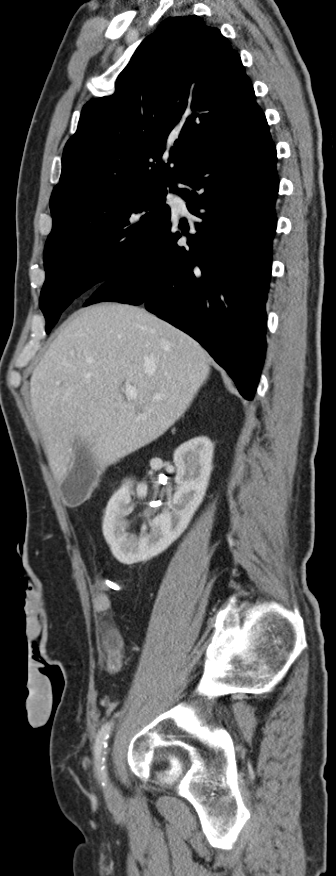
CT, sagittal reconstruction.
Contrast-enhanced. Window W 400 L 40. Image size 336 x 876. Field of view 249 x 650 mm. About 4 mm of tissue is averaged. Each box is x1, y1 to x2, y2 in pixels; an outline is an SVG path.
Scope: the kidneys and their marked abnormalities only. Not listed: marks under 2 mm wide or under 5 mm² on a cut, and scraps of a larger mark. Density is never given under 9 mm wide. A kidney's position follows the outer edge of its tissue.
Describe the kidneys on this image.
Right kidney x1=100 y1=433 x2=215 y2=567.
The right kidney shows no marked abnormality here.